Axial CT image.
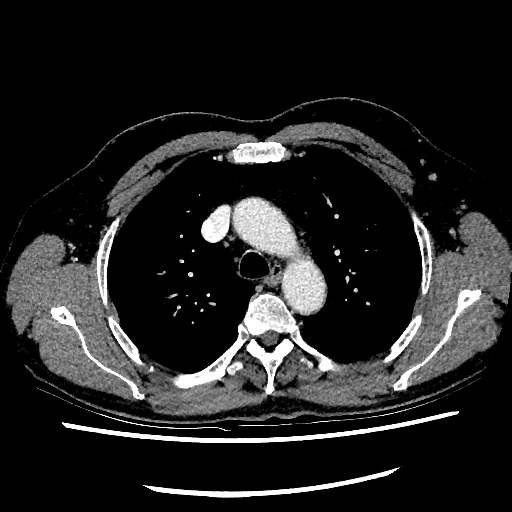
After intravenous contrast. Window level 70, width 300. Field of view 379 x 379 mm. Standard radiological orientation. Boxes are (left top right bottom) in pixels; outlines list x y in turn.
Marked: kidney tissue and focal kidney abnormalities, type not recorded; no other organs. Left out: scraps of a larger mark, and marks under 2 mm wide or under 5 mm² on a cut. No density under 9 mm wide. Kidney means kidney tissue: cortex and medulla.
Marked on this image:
The slice lies above the level of the kidneys, by about 21 cm; no kidney tissue is cut.